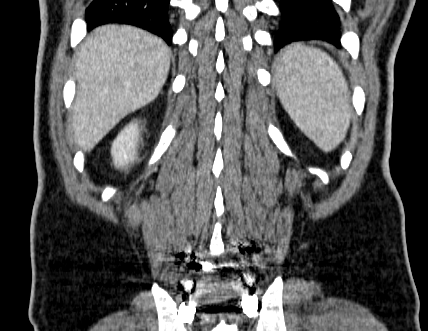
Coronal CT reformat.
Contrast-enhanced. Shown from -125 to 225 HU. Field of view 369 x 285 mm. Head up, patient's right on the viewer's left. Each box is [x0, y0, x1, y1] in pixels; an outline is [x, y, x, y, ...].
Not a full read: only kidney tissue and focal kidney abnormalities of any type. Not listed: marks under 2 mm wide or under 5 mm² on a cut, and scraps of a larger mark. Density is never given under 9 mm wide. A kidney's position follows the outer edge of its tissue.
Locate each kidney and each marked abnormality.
Right kidney tissue: outline [137, 120, 141, 121, 142, 127, 142, 138, 140, 141, 142, 143, 138, 154, 138, 158, 129, 167, 125, 169, 118, 169, 113, 163, 113, 155, 111, 154, 111, 147, 114, 144, 117, 136, 129, 124, 129, 122, 135, 122]. No left kidney on this image.
No focal abnormality is marked in the right kidney on this image.